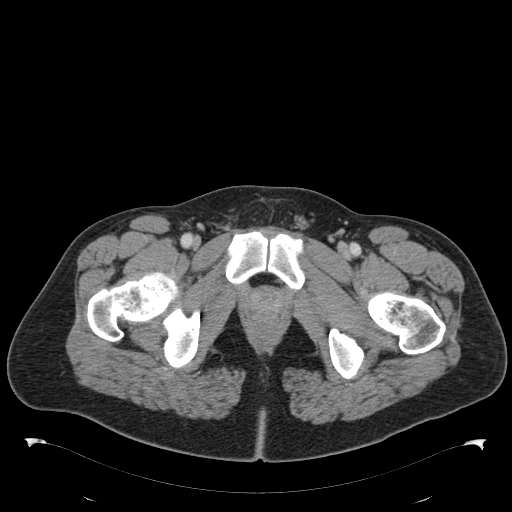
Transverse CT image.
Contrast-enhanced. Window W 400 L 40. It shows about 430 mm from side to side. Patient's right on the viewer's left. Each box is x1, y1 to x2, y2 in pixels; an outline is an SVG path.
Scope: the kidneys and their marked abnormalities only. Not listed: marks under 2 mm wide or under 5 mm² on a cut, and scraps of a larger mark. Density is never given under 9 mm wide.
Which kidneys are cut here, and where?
The slice lies below the level of the kidneys, by roughly 23 cm; no kidney tissue is cut.
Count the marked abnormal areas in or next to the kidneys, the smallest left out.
None.